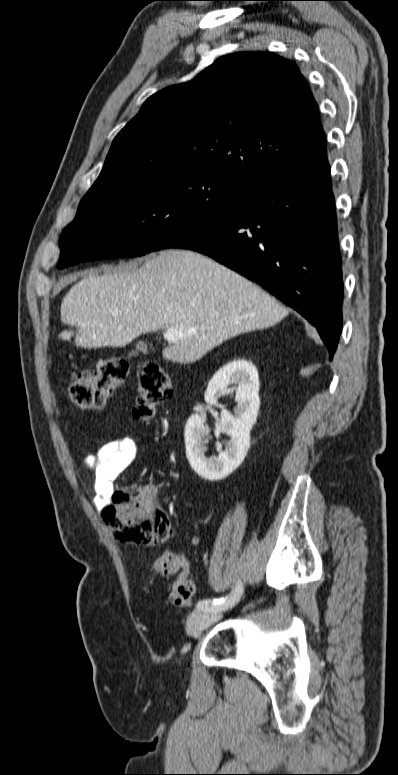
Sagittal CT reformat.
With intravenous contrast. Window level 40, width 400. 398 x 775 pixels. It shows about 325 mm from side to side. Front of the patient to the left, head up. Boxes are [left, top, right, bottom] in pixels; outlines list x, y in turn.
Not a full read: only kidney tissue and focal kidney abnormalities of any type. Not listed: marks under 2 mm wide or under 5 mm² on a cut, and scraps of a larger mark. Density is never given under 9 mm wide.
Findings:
Right kidney [182, 356, 262, 483].
No lesion is recorded in the right kidney on this cut.